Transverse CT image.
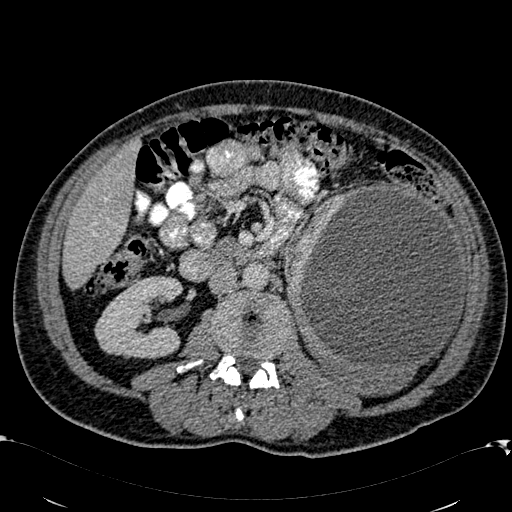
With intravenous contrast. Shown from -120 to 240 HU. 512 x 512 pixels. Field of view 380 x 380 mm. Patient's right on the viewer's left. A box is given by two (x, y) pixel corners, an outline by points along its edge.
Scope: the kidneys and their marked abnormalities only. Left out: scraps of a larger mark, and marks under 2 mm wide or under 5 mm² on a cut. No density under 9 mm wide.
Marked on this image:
Right kidney tissue: (92, 276)-(183, 359); the slice crosses its interpolar region. Left kidney tissue: outline (357, 186) (364, 187) (352, 193) (338, 206) (335, 213) (330, 217) (327, 222) (307, 258) (300, 280) (300, 303) (319, 342) (336, 357) (354, 365) (371, 369) (394, 369) (418, 366) (399, 390) (384, 394) (360, 393) (344, 384) (323, 367) (312, 353) (300, 334) (292, 318) (289, 307) (289, 270) (302, 235) (310, 225) (316, 212) (322, 204) (335, 195).
Lesion of the left kidney, 138 by 128 mm, outline (369, 186) (398, 189) (422, 195) (453, 224) (460, 237) (461, 248) (463, 250) (463, 254) (466, 260) (466, 282) (464, 300) (462, 303) (462, 308) (458, 318) (457, 325) (453, 335) (444, 347) (438, 353) (433, 355) (431, 358) (419, 366) (395, 369) (370, 369) (356, 366) (343, 361) (332, 355) (319, 343) (309, 321) (301, 308) (300, 279) (305, 262) (312, 247) (330, 216) (335, 212) (338, 205) (354, 191); mean about 15 HU, hypodense to the adjacent parenchyma (60 HU).
No lesion is recorded in the right kidney on this cut.